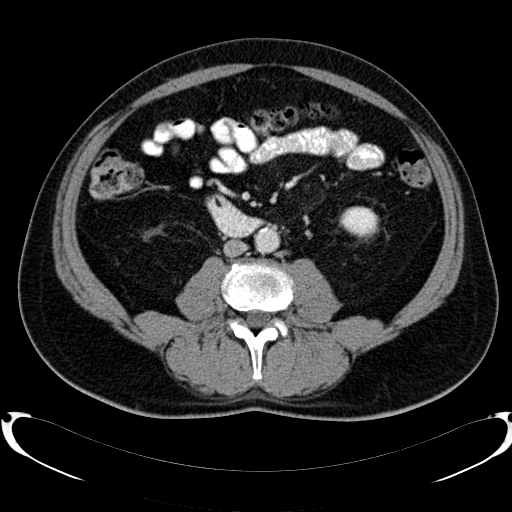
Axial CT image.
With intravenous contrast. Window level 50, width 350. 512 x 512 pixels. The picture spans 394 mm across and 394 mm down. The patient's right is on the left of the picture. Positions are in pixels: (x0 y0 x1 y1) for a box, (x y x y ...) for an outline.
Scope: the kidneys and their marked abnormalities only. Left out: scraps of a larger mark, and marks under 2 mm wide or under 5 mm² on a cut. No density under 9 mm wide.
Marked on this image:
The right kidney is not seen on this cut. The left renal parenchyma is at (341 206 379 235), at the level of its lower pole.
The left kidney shows no marked lesion here.